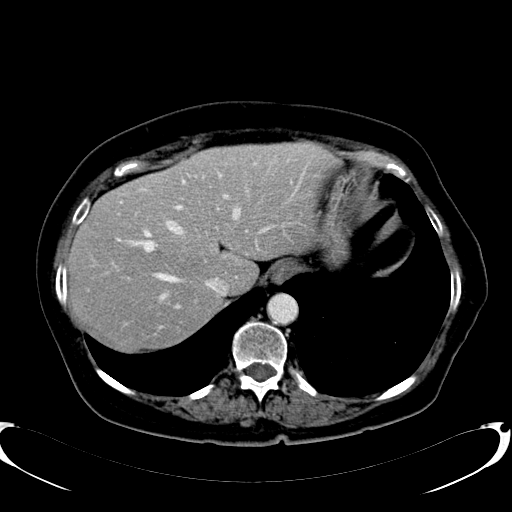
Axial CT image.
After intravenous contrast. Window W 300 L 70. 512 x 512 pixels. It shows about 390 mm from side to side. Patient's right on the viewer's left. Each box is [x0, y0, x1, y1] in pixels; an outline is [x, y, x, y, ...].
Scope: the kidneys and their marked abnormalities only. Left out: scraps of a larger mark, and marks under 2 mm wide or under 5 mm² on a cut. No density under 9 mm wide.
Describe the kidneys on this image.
This slice is about 3 cm above the level of the kidney and shows no kidney.